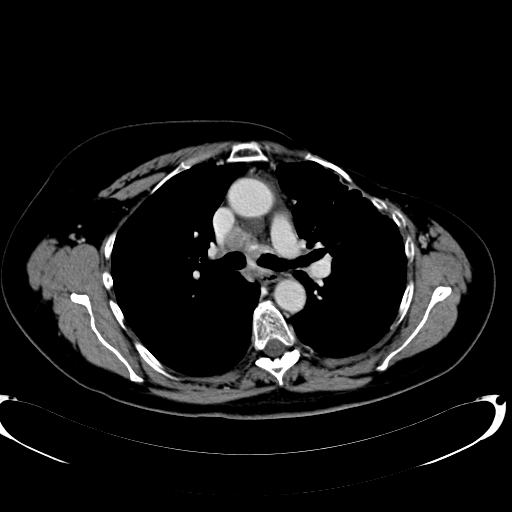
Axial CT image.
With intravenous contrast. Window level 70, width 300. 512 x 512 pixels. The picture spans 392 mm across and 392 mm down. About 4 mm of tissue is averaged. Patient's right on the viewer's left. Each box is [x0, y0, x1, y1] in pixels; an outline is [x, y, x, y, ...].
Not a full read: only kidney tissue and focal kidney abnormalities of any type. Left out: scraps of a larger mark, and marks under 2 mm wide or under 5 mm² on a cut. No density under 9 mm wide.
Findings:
This slice is about 17 cm above the level of the kidneys and shows no kidney.